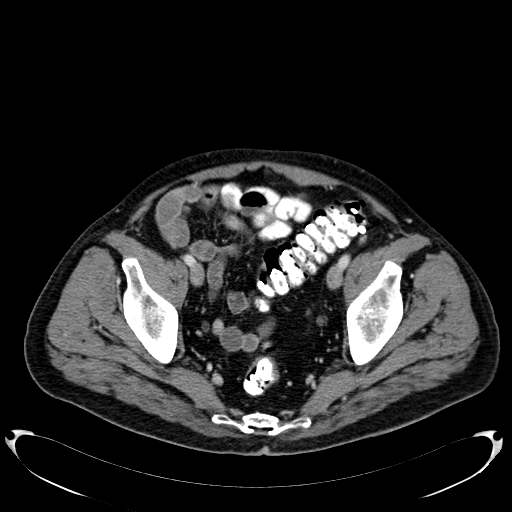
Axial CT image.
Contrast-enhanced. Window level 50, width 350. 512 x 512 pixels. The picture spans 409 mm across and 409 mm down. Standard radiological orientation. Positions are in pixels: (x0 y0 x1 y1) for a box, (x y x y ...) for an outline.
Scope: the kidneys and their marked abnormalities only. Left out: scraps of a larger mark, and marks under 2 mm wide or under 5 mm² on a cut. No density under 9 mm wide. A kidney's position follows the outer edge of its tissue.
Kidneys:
No kidney is on this slice, which lies about 14 cm below the level of the kidneys.